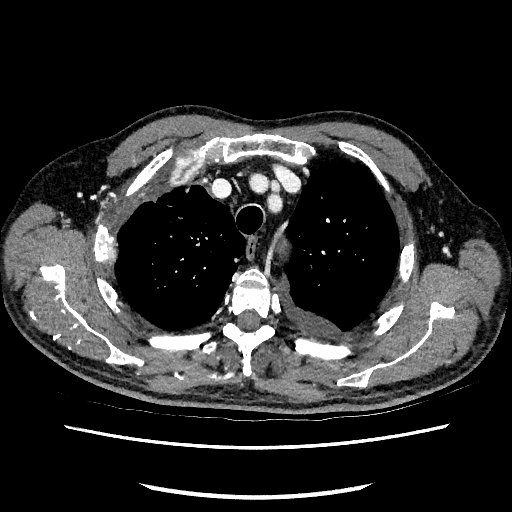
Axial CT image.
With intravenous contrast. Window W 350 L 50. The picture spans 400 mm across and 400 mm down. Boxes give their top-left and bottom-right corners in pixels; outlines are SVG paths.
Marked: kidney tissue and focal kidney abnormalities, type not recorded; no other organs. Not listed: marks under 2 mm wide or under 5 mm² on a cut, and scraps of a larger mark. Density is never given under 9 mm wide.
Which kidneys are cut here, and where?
This slice is roughly 19 cm above the level of the kidneys and shows no kidney.
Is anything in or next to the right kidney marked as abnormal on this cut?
No.
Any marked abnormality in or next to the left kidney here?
No.